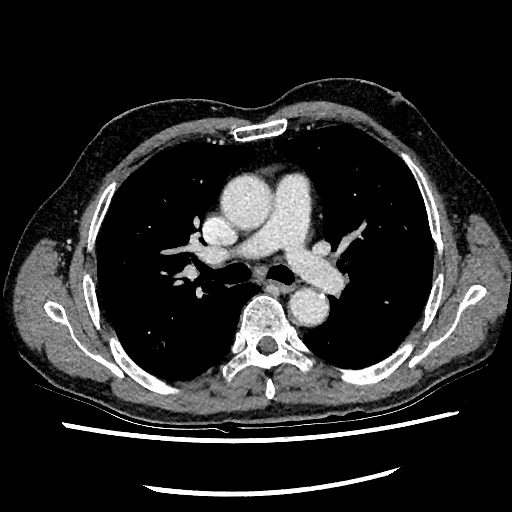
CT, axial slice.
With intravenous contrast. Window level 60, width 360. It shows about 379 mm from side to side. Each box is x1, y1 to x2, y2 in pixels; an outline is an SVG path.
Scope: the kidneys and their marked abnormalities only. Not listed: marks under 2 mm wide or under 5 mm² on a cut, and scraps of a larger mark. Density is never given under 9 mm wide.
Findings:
No kidney is on this slice, which lies about 17 cm above the level of the kidneys.